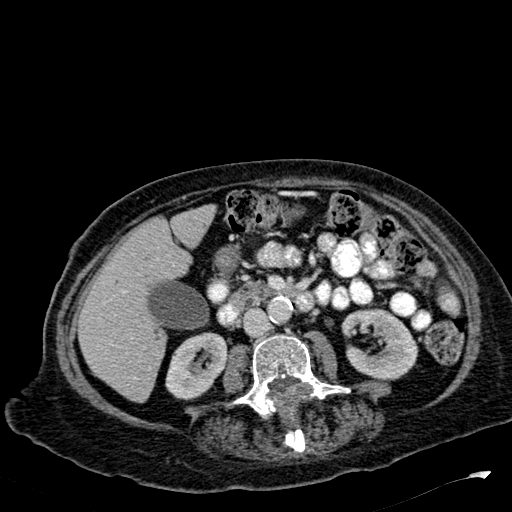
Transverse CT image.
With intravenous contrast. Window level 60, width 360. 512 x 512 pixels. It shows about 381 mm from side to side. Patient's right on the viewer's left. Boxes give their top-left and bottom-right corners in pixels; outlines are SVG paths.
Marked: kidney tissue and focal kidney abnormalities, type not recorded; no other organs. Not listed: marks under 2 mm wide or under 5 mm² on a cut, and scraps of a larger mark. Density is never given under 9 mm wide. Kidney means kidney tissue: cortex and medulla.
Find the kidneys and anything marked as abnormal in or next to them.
Right kidney x1=164 y1=331 x2=229 y2=401. The left renal parenchyma is at x1=340 y1=307 x2=420 y2=382.
Right renal focal abnormality, at x1=171 y1=352 x2=178 y2=357; under 5 mm on this cut.
No focal abnormality is recorded in the left kidney on this cut.